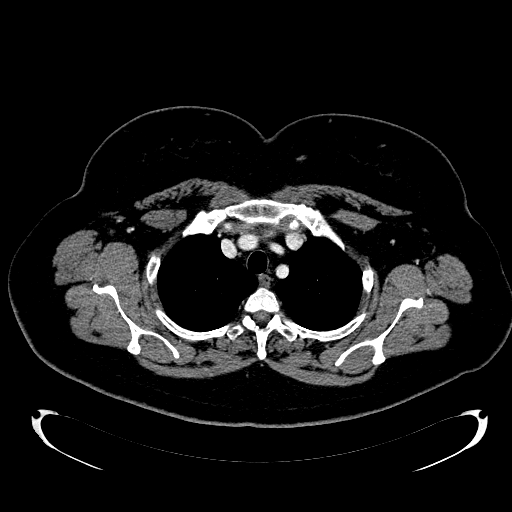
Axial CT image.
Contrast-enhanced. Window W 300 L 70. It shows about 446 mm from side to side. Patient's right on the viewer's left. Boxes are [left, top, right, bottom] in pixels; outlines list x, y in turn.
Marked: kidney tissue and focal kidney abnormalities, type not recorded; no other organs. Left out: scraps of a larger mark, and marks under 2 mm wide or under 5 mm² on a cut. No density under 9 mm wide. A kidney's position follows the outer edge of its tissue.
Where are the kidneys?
This slice is roughly 23 cm above the level of the kidneys and shows no kidney.
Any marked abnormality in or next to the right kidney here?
No.
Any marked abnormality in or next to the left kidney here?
No.